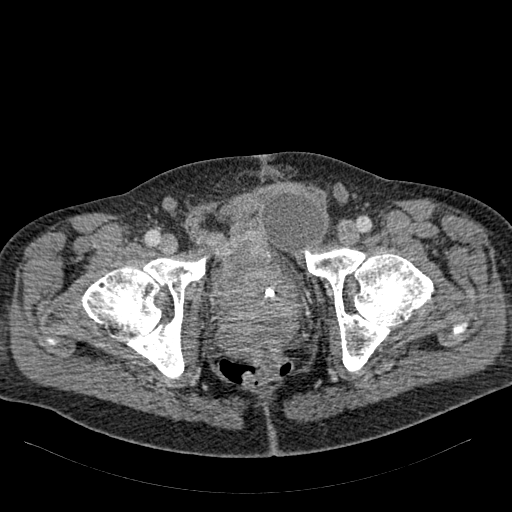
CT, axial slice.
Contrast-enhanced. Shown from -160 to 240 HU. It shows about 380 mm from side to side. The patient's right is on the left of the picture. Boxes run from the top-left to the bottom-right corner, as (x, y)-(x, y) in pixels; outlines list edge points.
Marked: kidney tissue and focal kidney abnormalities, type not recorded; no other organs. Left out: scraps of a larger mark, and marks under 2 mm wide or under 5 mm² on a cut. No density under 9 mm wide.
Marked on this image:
No kidney is on this slice, which lies about 17 cm below the level of the kidneys.